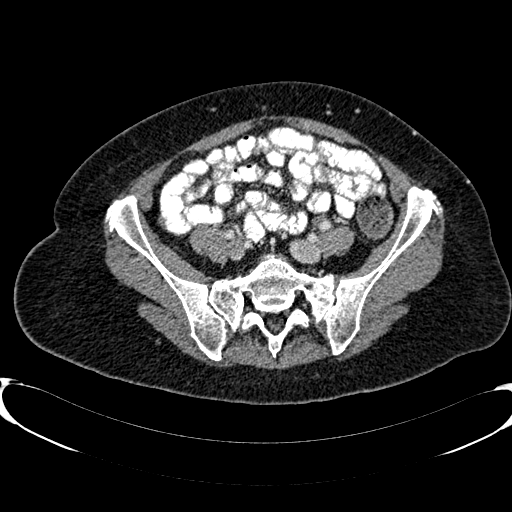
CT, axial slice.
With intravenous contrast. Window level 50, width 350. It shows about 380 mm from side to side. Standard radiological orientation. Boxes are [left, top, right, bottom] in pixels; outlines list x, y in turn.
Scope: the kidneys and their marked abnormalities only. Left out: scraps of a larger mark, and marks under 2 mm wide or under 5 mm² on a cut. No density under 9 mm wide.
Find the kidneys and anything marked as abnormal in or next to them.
No kidney is on this slice, which lies roughly 7 cm below the level of the kidneys.